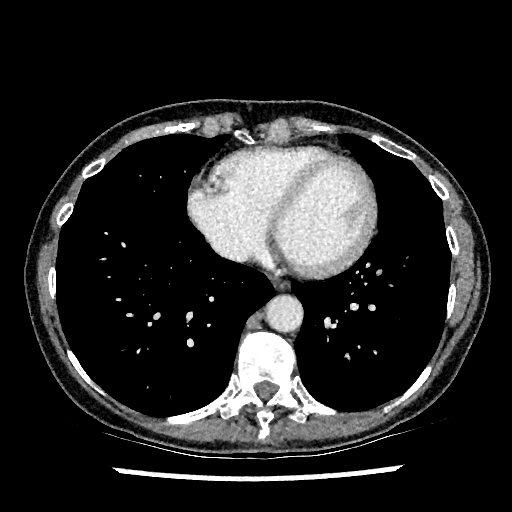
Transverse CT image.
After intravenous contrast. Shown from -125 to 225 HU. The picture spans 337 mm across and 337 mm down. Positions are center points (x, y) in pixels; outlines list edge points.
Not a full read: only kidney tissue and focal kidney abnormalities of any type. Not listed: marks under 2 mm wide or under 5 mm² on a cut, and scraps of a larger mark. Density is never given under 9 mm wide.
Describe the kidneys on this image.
No kidney is on this slice, which lies about 7 cm above the level of the kidneys.